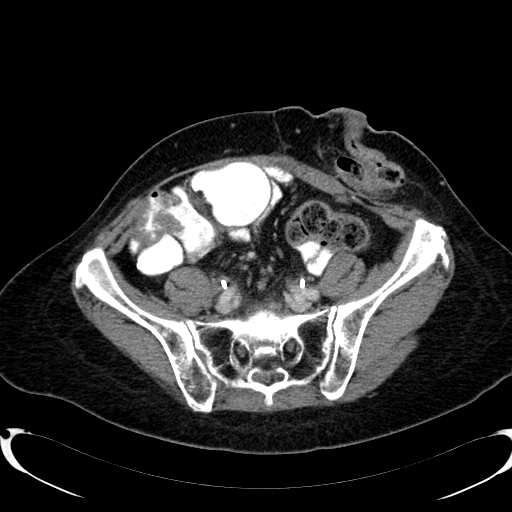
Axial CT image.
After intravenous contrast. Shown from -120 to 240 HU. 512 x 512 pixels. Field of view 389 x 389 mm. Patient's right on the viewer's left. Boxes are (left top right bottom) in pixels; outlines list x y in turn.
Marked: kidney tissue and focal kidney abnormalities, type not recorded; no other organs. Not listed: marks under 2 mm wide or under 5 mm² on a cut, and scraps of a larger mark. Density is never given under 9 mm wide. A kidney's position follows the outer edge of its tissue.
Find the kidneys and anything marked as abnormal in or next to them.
This slice is about 9 cm below the level of the kidneys and shows no kidney.